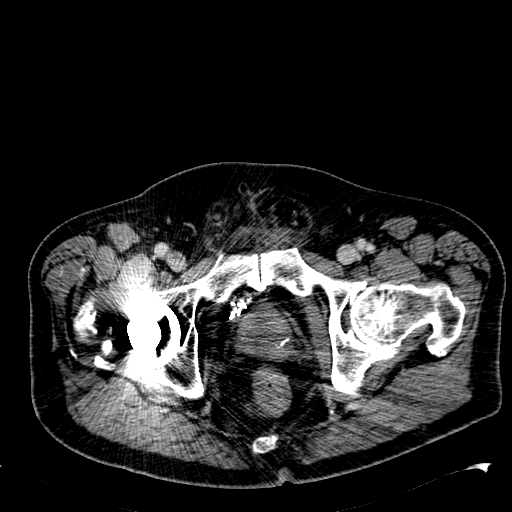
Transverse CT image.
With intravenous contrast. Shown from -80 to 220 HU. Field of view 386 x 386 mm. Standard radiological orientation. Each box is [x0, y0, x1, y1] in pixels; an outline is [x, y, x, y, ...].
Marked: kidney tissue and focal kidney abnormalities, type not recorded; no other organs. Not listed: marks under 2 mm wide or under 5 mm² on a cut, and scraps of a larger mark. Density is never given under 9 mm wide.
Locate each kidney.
No kidney is on this slice, which lies roughly 15 cm below the level of the kidney.
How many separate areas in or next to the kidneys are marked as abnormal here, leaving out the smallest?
None.